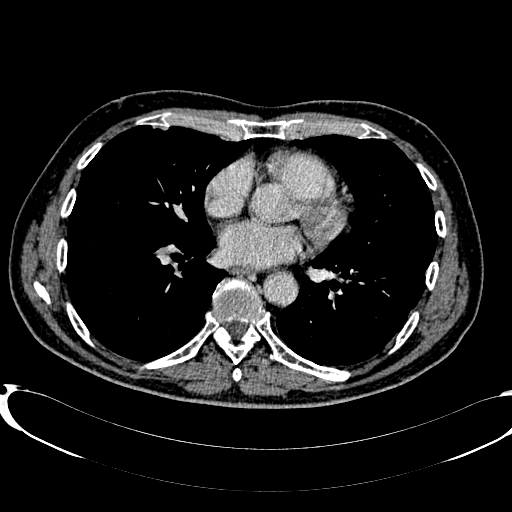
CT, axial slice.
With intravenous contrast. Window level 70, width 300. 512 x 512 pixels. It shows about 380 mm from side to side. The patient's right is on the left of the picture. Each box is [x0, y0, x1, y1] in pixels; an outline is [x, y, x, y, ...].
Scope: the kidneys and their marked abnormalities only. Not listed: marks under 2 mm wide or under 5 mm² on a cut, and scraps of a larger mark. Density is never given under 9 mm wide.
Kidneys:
This slice is about 16 cm above the level of the kidney and shows no kidney.